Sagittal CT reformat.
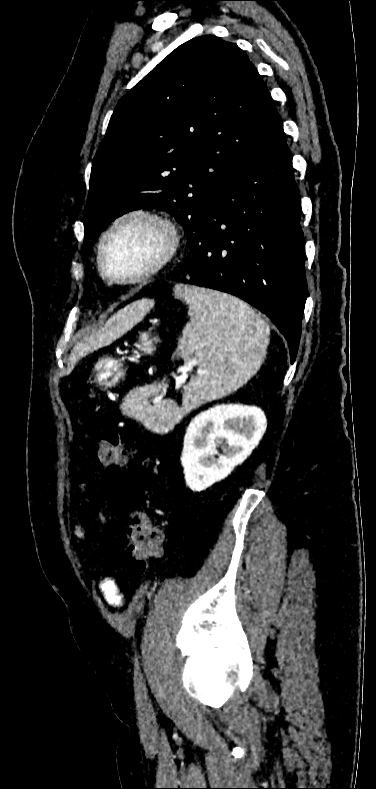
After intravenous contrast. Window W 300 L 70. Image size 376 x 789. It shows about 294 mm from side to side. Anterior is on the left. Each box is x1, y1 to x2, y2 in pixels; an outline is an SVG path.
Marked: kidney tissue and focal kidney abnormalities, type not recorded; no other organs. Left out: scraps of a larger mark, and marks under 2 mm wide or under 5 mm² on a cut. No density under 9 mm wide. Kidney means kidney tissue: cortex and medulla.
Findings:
The left renal parenchyma is at x1=181 y1=402 x2=269 y2=492.
No focal abnormality is recorded in the left kidney on this cut.